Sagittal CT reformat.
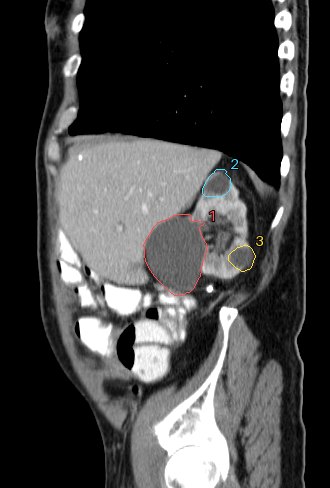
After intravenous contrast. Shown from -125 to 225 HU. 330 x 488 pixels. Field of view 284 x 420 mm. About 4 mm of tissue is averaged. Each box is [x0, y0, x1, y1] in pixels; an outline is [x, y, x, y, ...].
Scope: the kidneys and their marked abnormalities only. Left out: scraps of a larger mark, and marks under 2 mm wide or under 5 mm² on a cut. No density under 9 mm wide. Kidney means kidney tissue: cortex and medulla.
Right kidney tissue: outline [229, 180, 238, 188, 239, 197, 243, 199, 244, 204, 246, 206, 248, 218, 247, 241, 249, 247, 241, 248, 230, 256, 230, 260, 241, 271, 229, 280, 221, 280, 211, 275, 200, 275, 201, 261, 204, 257, 205, 251, 205, 244, 202, 238, 211, 246, 211, 252, 215, 254, 223, 254, 229, 248, 231, 242, 237, 236, 236, 235, 234, 235, 234, 226, 232, 223, 223, 219, 223, 217, 220, 214, 217, 213, 213, 215, 214, 219, 210, 221, 203, 230, 202, 237, 198, 232, 198, 226, 203, 224, 192, 223, 190, 221, 190, 215, 194, 211, 202, 192, 206, 195, 221, 195, 228, 190, 230, 185].
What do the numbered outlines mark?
1. Lesion of the right kidney, anterior part, 6.8 x 5.2 cm, mean about 15 HU, near water density.
2. 2.6 x 1.9 cm lesion of the right kidney, average density 10 HU, hypodense to the adjacent parenchyma (110 HU).
3. The right kidney has a lesion of 2.1 x 1.9 cm, posterior part, mean about 10 HU, near water density, lower than the kidney tissue beside it (about 85 HU).
Marked but not outlined on the picture:
0.9 x 0.6 cm lesion of the right kidney, at [211, 212, 224, 220].